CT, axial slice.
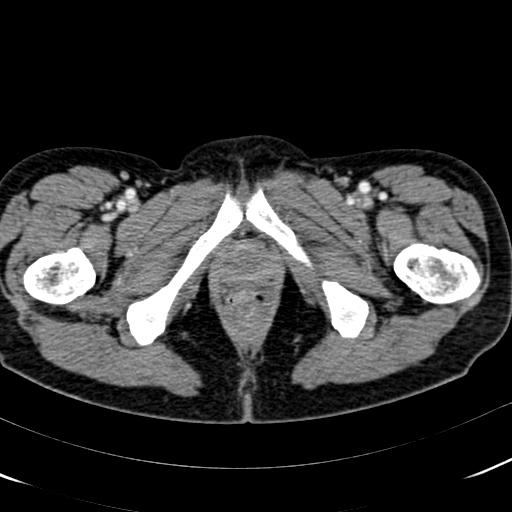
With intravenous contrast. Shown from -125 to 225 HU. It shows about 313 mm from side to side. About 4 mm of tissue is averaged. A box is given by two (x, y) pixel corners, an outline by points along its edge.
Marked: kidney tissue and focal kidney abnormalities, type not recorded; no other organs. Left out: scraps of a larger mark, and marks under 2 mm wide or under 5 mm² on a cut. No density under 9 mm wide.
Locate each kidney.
The slice lies below the level of the kidneys, by about 21 cm; no kidney tissue is cut.
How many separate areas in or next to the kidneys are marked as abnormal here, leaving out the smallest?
None.